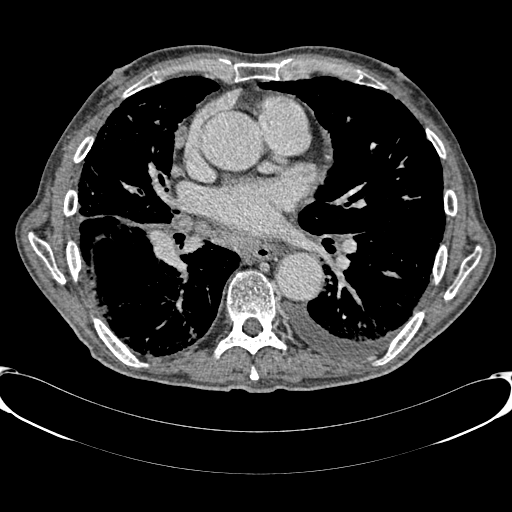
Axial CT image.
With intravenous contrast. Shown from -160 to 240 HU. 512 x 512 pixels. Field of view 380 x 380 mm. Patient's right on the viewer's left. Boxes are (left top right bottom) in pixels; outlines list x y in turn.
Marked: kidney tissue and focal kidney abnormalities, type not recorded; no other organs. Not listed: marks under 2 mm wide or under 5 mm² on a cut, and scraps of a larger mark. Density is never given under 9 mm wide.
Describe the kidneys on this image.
This slice is roughly 11 cm above the level of the kidneys and shows no kidney.